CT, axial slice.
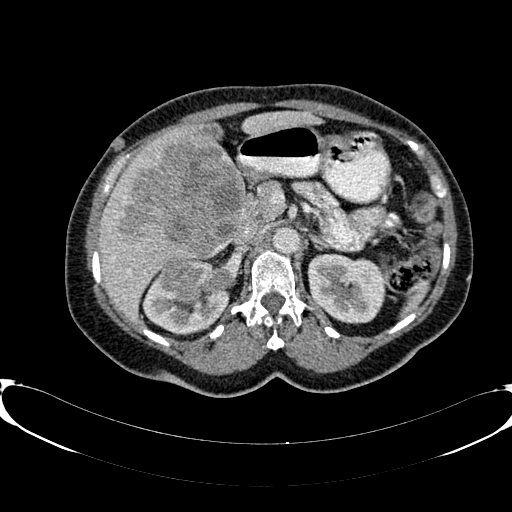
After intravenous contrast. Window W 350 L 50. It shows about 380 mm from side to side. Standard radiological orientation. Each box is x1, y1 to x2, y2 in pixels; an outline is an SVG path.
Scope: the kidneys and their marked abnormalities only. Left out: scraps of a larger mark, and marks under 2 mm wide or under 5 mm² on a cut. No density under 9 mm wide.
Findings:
Right kidney tissue: outline M187 261L204 262L205 264H209L214 267L216 270L227 271L230 275L229 293L222 313L213 324L208 327H203L200 330L193 333L175 334L171 331H167L168 330L164 327L153 324L144 313L143 307L149 291L156 279L161 276L163 287L168 292L175 295L189 296L193 295L198 290L200 274L193 270L186 263Z, at the level of its interpolar region. Left kidney tissue: outline M322 255H340L348 257L349 259L354 261L360 259L371 260L381 269L385 278L387 279V283L385 284V298L379 313L372 321L364 323H349L338 321L337 319L331 317L325 310L321 309L312 300L309 275L307 274V271L309 270L311 260L315 257Z; the slice crosses its upper pole.
3.1 x 2.6 cm focal lesion of the right kidney, anterior part, at x1=161 y1=260 x2=201 y2=297; about 65 HU inside.
No focal abnormality is marked in the left kidney on this image.